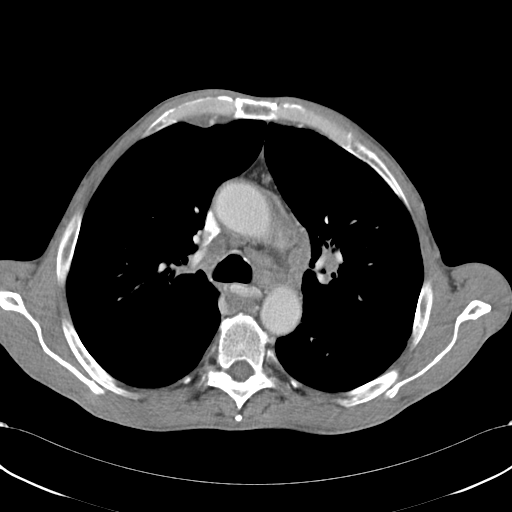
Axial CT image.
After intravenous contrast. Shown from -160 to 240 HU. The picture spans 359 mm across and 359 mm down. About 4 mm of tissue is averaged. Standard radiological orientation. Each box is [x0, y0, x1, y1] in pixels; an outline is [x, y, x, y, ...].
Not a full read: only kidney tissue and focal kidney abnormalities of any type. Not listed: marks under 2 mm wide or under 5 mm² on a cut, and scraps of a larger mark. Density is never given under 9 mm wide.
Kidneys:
The slice lies above the level of the kidney, by about 21 cm; no kidney tissue is cut.